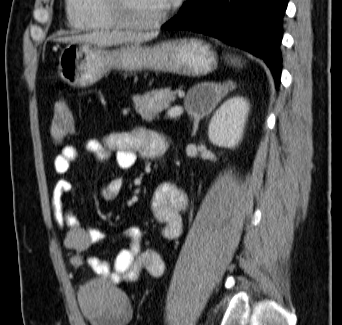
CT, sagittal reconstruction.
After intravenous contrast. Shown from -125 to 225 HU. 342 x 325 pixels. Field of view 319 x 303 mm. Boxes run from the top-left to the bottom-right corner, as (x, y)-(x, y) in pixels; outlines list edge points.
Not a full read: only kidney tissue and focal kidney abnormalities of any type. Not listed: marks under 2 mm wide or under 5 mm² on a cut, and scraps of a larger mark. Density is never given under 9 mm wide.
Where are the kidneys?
Left kidney tissue: (207, 94)-(251, 150).
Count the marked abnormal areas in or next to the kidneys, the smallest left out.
None.
No abnormality is recorded in the left kidney on this cut.